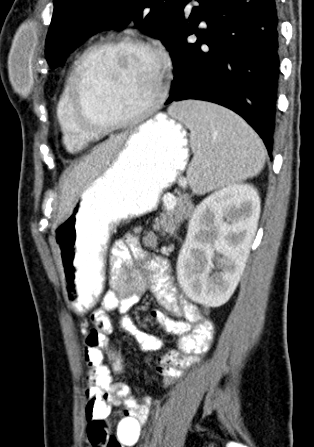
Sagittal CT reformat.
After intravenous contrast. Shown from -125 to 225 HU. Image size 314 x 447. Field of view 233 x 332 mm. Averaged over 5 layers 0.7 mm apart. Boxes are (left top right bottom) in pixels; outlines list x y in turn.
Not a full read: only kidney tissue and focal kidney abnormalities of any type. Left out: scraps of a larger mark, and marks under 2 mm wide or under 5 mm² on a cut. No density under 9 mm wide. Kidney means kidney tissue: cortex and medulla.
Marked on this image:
Left kidney (174 181 263 309).
The left kidney shows no marked lesion here.